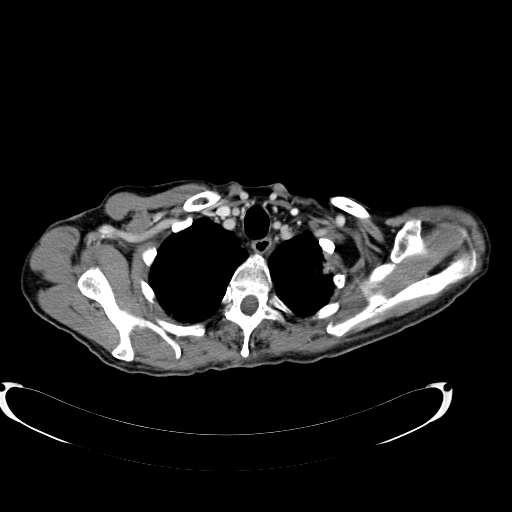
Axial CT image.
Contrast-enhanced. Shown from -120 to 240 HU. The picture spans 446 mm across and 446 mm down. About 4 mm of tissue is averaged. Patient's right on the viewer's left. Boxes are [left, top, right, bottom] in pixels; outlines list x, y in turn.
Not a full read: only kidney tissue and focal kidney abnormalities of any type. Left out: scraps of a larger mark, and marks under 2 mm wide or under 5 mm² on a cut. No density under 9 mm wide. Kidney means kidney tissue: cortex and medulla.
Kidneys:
The slice lies above the level of the kidneys, by roughly 27 cm; no kidney tissue is cut.